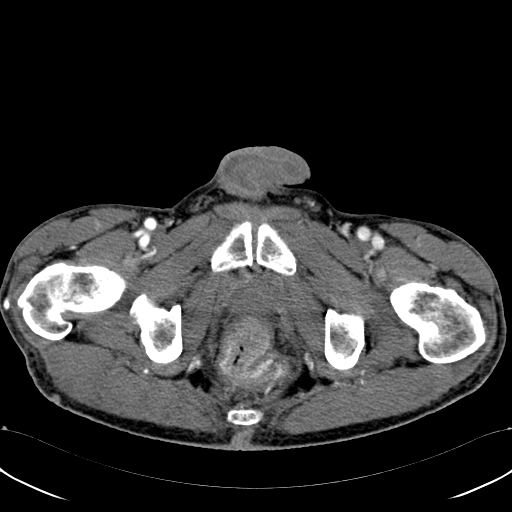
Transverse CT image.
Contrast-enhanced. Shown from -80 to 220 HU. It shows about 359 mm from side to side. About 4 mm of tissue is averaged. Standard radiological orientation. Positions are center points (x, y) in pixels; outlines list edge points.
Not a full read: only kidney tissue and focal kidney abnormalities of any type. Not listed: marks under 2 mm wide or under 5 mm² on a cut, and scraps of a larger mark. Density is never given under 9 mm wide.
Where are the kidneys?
This slice is roughly 18 cm below the level of the kidney and shows no kidney.
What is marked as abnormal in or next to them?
None.